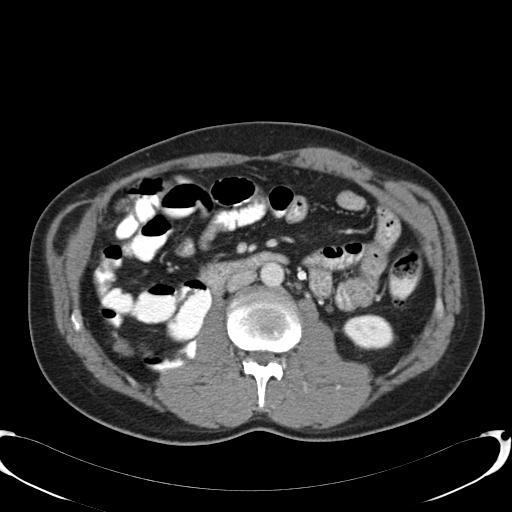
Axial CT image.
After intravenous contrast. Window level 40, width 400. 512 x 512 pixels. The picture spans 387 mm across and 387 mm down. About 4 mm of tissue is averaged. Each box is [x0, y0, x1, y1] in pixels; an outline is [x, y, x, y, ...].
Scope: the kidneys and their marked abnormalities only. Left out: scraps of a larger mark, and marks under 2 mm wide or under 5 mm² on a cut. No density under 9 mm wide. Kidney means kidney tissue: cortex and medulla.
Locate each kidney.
No right kidney on this image. Left kidney tissue: [342, 313, 395, 350], cut through its lower pole.
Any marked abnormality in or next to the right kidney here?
No.
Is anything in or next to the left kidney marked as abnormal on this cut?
None to list on this cut.